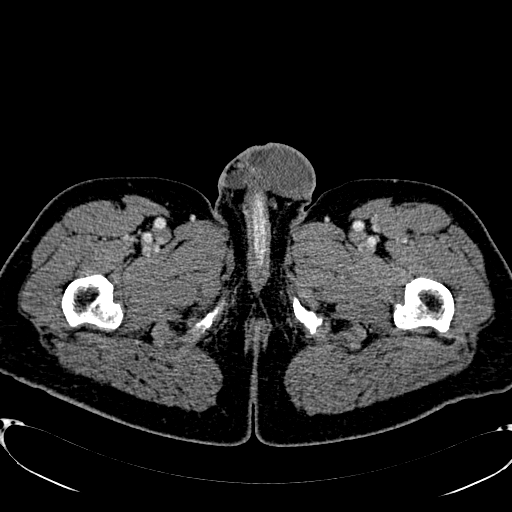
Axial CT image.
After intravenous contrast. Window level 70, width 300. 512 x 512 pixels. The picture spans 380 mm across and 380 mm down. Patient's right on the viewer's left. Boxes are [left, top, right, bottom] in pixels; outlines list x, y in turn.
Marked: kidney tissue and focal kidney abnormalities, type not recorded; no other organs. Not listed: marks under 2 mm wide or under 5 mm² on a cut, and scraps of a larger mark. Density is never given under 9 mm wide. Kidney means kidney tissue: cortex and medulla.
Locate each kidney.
This slice is roughly 25 cm below the level of the kidney and shows no kidney.
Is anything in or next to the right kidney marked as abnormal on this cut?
No.
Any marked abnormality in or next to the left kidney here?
No.